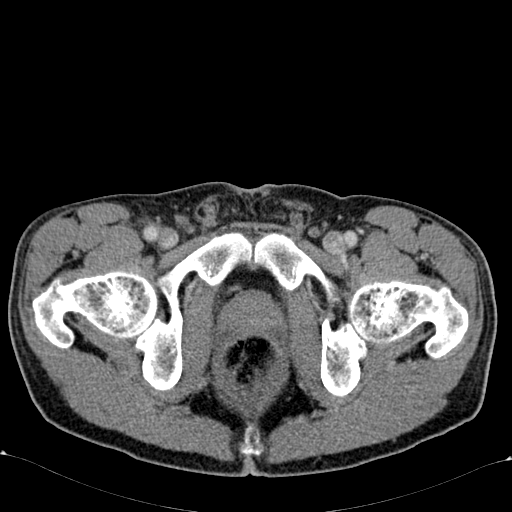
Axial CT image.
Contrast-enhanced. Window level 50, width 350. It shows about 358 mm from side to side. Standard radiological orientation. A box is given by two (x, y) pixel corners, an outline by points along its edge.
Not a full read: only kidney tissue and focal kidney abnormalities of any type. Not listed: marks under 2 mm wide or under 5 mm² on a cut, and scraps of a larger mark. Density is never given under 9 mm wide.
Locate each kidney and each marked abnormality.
This slice is about 19 cm below the level of the kidney and shows no kidney.